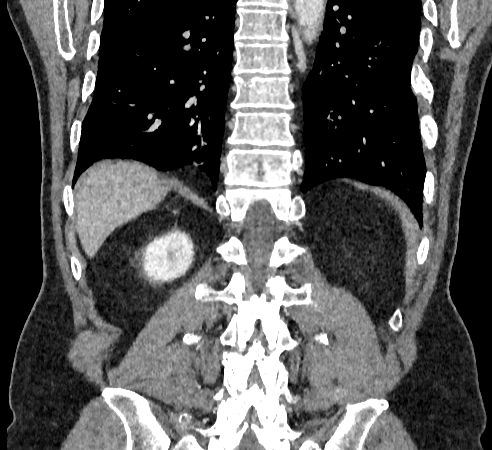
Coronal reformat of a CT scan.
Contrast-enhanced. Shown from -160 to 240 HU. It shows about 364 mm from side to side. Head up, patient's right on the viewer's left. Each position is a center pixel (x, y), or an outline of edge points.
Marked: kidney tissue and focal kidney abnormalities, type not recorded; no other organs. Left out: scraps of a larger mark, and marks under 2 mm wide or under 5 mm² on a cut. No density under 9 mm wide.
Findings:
Right kidney tissue: outline (176, 232) (185, 235) (190, 240) (192, 245) (192, 260) (186, 271) (180, 276) (170, 281) (154, 281) (146, 271) (146, 267) (143, 260) (145, 249) (152, 241) (157, 238) (167, 236). No left kidney on this image.
No focal abnormality is recorded in the right kidney on this cut.